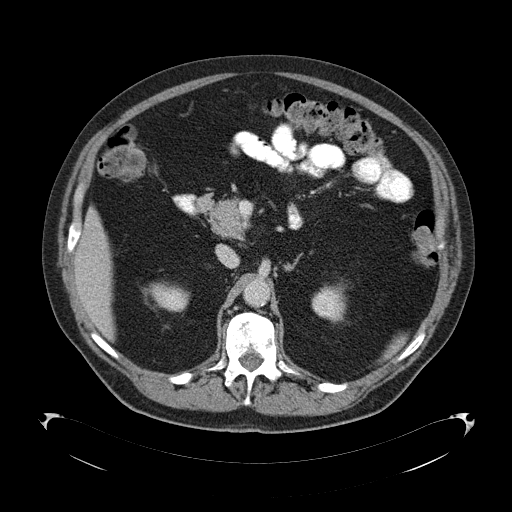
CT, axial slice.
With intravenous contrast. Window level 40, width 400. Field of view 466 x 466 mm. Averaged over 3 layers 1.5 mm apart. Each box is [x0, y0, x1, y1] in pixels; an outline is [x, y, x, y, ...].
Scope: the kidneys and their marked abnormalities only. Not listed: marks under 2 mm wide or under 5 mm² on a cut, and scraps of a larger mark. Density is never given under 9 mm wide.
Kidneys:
Right kidney [149, 282, 190, 314]. The left renal parenchyma is at [310, 285, 348, 323].
No focal abnormality is marked in either kidney on this image.